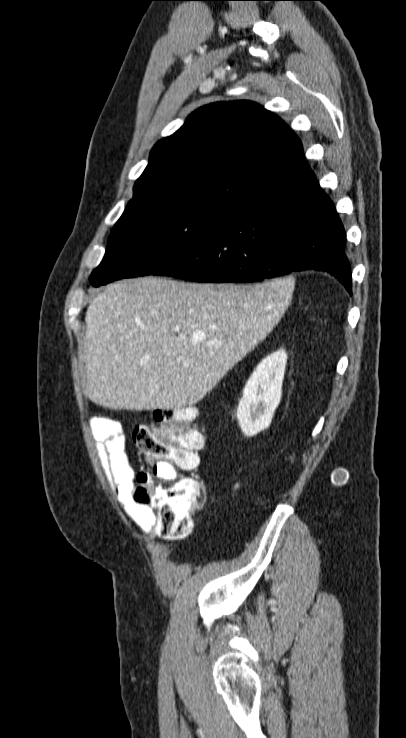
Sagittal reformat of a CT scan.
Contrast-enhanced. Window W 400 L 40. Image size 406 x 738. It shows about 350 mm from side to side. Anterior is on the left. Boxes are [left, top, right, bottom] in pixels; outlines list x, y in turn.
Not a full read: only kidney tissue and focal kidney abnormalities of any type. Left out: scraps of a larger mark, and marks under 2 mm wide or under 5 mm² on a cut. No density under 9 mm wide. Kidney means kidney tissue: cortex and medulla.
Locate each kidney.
Right kidney tissue: [235, 348, 289, 439].
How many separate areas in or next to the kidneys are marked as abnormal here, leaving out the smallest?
None.
No focal abnormality is marked in the right kidney on this image.